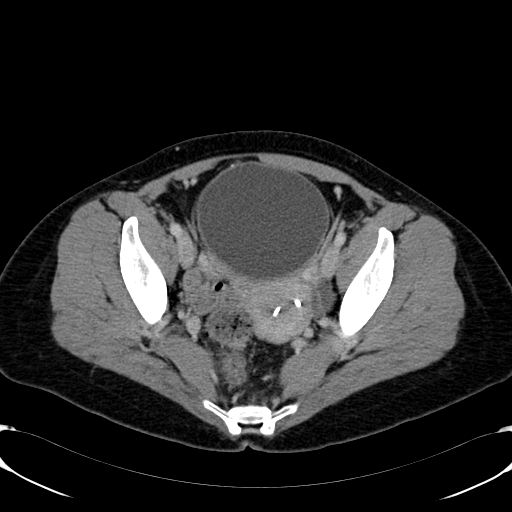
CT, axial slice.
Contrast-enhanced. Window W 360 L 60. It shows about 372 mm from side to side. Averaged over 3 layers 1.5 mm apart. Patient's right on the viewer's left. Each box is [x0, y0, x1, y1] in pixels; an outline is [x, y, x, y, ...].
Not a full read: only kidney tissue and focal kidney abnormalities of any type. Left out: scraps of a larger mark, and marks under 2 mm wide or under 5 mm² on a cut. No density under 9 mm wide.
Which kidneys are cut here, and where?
The slice lies below the level of the kidneys, by about 11 cm; no kidney tissue is cut.
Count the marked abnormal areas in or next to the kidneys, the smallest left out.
None.